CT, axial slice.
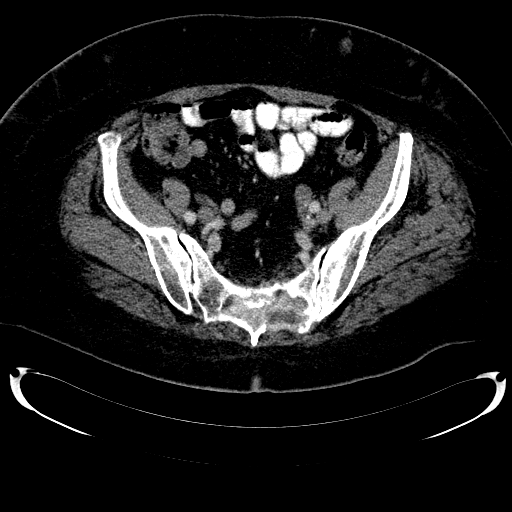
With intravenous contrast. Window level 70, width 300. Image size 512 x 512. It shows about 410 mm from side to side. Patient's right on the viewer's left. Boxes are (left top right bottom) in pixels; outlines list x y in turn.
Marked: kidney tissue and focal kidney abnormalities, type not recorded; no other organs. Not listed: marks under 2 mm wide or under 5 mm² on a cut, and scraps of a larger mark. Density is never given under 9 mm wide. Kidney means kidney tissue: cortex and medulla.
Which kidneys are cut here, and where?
No kidney is on this slice, which lies about 8 cm below the level of the kidney.
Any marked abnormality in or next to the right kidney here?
No.
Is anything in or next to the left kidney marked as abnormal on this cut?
No.